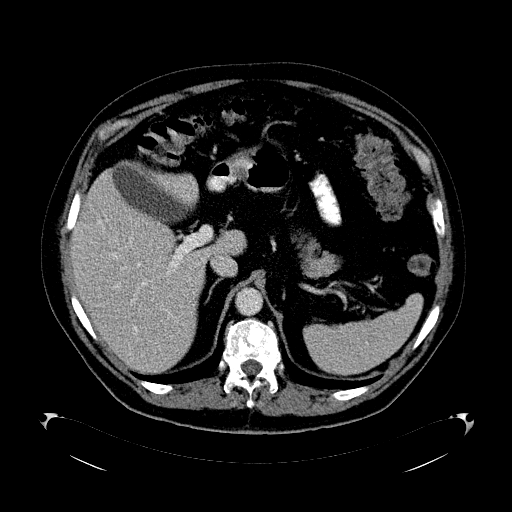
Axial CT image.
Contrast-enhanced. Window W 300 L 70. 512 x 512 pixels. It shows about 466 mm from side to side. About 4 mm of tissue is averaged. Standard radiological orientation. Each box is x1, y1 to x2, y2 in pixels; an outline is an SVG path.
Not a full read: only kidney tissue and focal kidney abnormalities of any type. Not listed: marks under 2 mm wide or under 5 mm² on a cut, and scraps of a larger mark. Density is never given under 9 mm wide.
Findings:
This slice is roughly 4 cm above the level of the kidneys and shows no kidney.